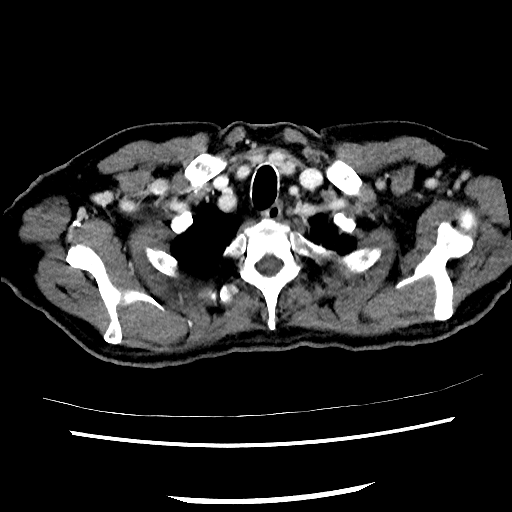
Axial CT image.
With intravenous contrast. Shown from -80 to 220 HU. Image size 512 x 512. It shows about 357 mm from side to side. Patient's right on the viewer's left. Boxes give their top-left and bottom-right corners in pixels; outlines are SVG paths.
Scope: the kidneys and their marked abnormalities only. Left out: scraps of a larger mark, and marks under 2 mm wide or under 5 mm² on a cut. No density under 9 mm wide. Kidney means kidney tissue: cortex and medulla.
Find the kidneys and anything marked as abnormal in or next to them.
The slice lies above the level of the kidneys, by roughly 24 cm; no kidney tissue is cut.